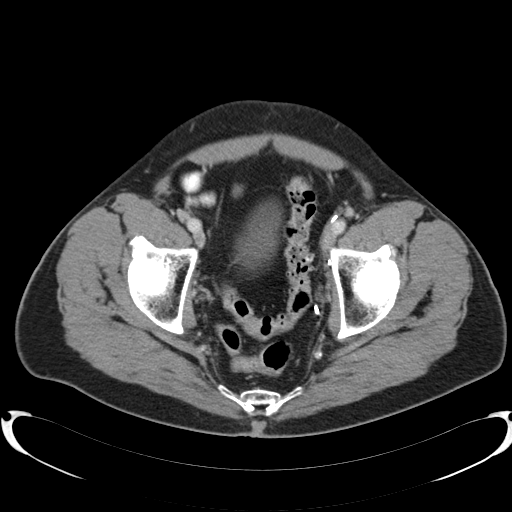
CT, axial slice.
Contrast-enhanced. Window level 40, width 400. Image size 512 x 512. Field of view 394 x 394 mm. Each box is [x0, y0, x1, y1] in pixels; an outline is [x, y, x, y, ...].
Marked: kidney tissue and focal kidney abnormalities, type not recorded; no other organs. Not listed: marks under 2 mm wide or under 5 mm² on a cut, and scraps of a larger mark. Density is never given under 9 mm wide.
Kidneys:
The slice lies below the level of the kidneys, by about 15 cm; no kidney tissue is cut.